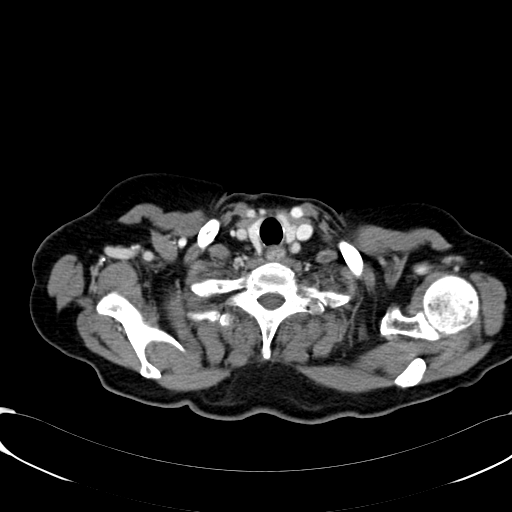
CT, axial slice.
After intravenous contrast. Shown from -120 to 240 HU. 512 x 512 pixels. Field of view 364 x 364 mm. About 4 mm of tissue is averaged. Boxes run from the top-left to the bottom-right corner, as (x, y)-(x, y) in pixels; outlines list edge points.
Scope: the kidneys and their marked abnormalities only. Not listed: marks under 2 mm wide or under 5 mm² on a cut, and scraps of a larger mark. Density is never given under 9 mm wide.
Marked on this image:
No kidney is on this slice, which lies about 28 cm above the level of the kidneys.